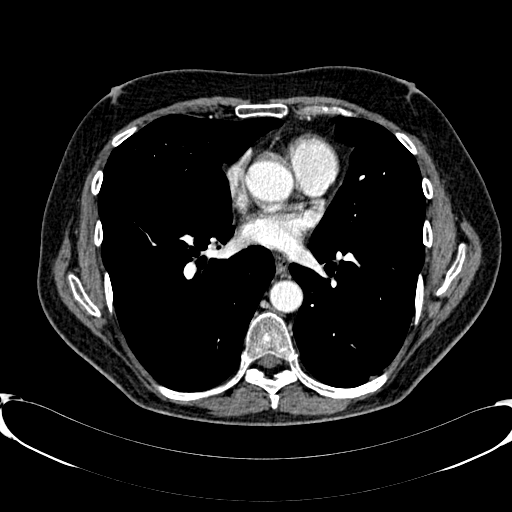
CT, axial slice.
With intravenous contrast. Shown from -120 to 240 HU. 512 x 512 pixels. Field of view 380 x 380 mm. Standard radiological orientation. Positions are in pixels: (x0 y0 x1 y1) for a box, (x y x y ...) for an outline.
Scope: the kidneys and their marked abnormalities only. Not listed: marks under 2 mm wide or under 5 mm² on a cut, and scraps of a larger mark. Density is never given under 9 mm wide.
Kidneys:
This slice is roughly 15 cm above the level of the kidneys and shows no kidney.